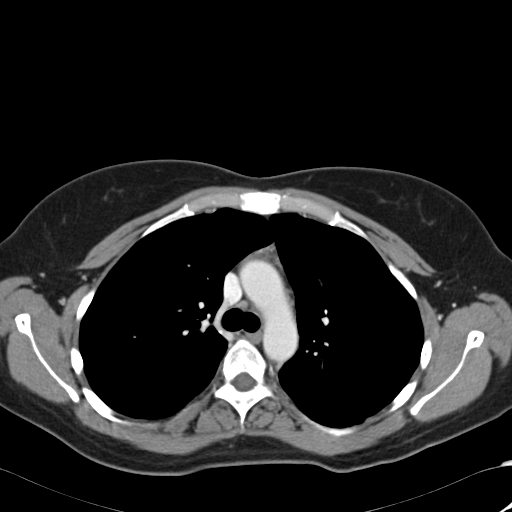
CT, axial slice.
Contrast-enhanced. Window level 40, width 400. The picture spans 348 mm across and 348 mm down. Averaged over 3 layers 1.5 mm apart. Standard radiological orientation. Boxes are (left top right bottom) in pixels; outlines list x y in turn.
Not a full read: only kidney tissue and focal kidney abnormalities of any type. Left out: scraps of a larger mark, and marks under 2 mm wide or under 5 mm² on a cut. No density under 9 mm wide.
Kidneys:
No kidney is on this slice, which lies about 17 cm above the level of the kidneys.